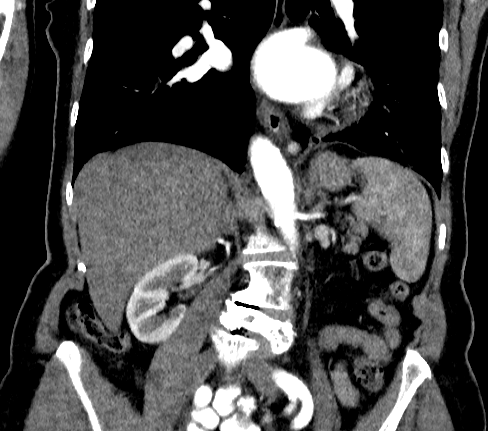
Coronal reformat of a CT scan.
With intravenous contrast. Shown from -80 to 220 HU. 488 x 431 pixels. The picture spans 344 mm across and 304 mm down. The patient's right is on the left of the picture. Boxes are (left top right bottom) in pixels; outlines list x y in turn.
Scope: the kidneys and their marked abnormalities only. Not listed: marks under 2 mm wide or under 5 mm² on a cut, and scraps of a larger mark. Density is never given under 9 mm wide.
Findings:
The right renal parenchyma is at (124 252 203 345). No left kidney on this image.
The right kidney shows no marked focal abnormality here.